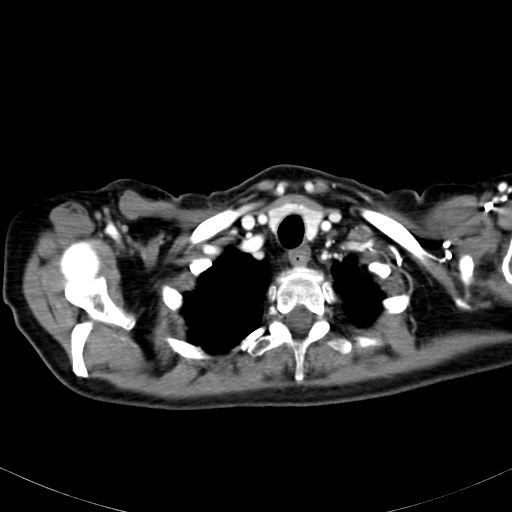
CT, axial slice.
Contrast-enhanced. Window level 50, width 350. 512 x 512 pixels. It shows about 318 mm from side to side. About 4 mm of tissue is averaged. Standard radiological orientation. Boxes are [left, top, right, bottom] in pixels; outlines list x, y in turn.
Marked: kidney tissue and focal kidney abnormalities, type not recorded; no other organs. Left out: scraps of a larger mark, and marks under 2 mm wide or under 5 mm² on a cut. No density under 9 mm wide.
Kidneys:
No kidney is on this slice, which lies roughly 24 cm above the level of the kidneys.